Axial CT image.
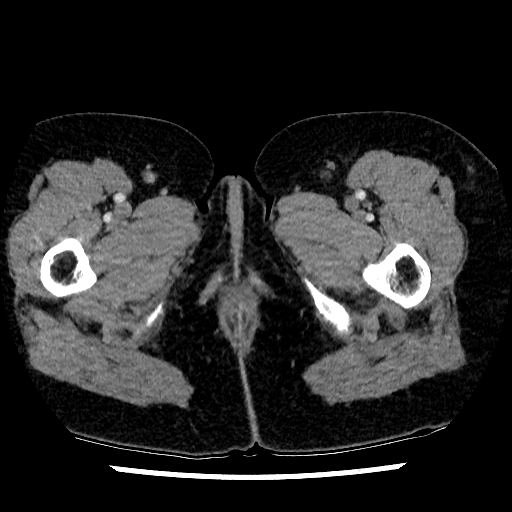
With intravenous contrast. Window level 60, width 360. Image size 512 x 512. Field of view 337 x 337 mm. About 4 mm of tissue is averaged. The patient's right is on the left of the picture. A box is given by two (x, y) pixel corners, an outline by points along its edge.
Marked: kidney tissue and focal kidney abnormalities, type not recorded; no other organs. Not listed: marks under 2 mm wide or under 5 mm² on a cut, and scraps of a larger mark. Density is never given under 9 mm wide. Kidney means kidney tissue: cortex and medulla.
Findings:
This slice is roughly 24 cm below the level of the kidneys and shows no kidney.